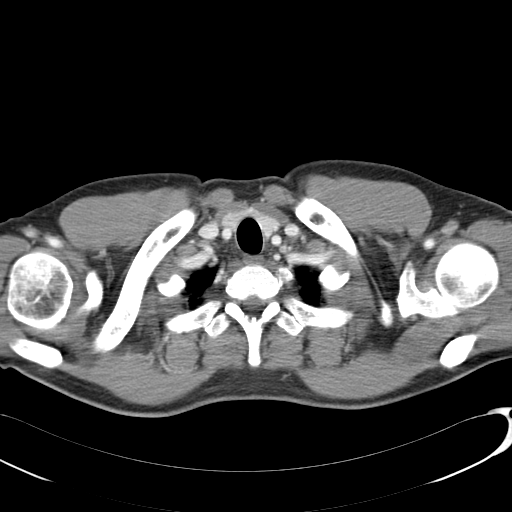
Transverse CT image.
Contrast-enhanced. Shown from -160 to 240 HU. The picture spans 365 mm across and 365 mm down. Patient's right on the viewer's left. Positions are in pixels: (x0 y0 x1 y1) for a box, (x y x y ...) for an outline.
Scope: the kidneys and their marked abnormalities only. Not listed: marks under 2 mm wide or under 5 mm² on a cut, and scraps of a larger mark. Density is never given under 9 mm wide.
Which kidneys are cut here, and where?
No kidney is on this slice, which lies roughly 28 cm above the level of the kidneys.
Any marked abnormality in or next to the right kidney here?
No.
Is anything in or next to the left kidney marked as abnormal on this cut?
No.